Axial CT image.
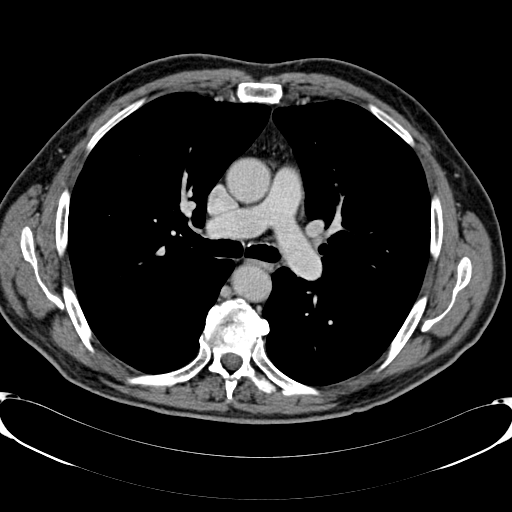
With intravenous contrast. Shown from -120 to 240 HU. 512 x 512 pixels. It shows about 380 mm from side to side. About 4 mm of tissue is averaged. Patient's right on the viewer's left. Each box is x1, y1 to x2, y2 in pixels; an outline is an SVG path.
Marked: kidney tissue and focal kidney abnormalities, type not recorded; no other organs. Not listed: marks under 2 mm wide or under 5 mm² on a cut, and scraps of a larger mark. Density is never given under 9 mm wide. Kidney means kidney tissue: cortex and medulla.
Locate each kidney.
No kidney is on this slice, which lies about 16 cm above the level of the kidneys.
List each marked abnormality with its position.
None.